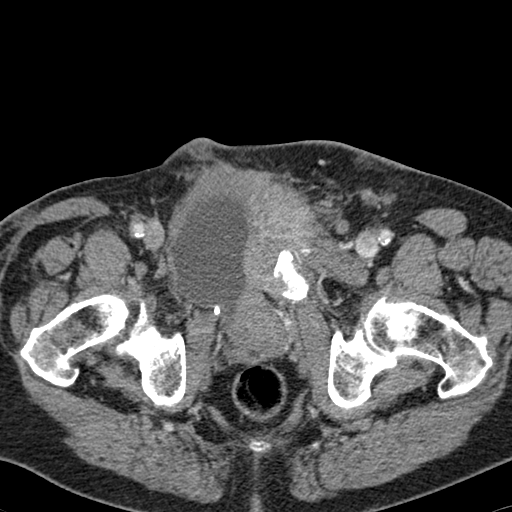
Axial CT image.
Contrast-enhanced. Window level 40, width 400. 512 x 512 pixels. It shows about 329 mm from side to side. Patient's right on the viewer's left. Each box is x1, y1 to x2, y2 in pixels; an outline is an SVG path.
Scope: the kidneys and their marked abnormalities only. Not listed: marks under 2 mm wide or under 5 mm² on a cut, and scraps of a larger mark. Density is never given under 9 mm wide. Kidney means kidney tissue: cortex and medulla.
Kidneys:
This slice is roughly 17 cm below the level of the kidneys and shows no kidney.